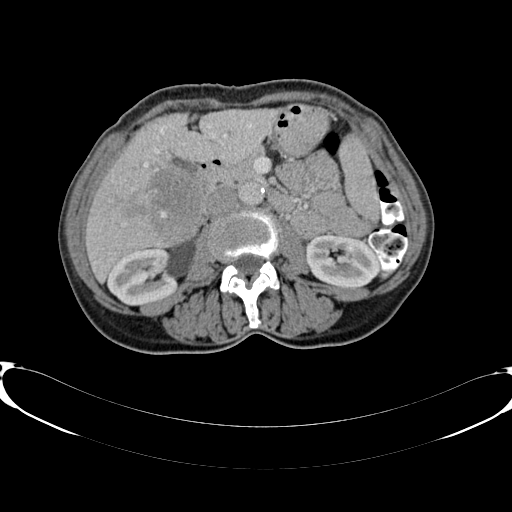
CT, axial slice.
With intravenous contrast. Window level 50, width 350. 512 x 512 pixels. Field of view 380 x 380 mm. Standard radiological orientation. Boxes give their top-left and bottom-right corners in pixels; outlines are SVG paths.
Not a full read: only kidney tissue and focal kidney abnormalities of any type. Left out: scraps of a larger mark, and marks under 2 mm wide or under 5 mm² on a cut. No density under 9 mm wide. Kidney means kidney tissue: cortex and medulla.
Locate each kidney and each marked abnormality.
Right kidney x1=105 y1=247 x2=179 y2=308. The left renal parenchyma is at x1=305 y1=233 x2=382 y2=290.
No focal lesion is recorded in either kidney on this cut.